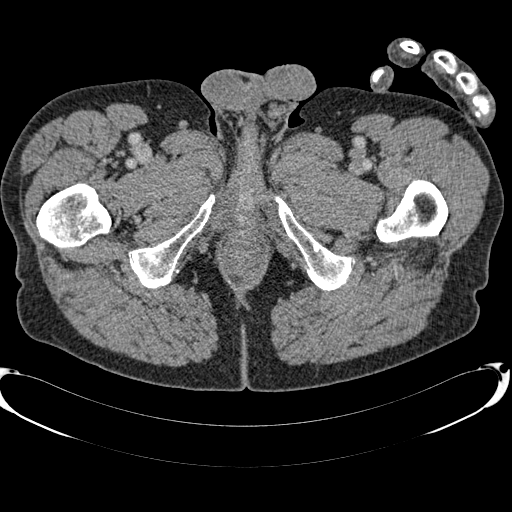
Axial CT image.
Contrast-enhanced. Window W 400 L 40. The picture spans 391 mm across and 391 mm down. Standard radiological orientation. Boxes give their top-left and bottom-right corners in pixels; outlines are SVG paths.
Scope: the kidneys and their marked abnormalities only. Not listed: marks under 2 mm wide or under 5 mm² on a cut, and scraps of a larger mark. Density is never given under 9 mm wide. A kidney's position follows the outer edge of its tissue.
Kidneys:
The slice lies below the level of the kidneys, by roughly 23 cm; no kidney tissue is cut.